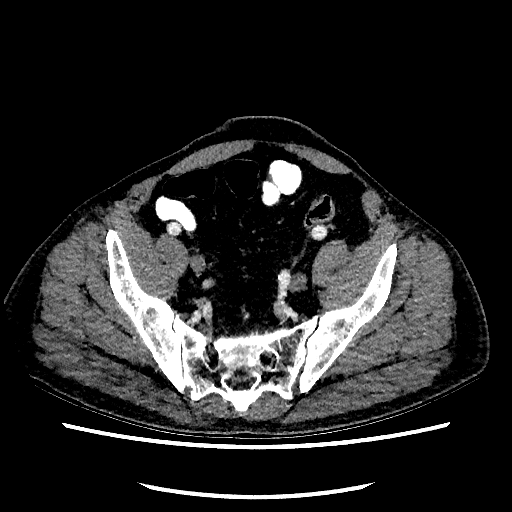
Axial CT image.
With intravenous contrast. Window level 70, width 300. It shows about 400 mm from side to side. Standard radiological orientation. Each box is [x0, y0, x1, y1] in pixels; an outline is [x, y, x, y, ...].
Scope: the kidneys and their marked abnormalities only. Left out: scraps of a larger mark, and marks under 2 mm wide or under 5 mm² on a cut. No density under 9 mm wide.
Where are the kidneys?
The slice lies below the level of the kidneys, by roughly 11 cm; no kidney tissue is cut.
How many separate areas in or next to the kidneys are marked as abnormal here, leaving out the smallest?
None.